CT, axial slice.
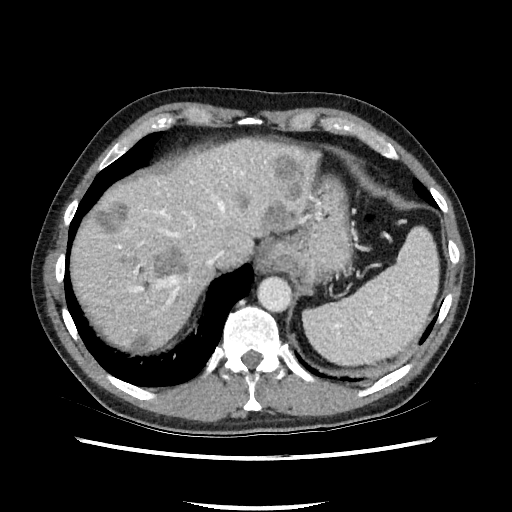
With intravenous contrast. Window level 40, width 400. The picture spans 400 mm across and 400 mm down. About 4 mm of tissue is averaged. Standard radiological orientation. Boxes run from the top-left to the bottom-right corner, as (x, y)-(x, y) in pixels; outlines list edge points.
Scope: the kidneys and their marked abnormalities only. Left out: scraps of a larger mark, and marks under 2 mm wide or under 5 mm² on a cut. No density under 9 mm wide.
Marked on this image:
No kidney is on this slice, which lies roughly 4 cm above the level of the kidneys.